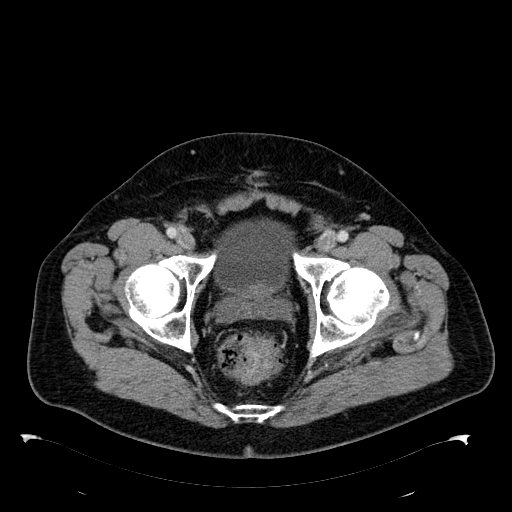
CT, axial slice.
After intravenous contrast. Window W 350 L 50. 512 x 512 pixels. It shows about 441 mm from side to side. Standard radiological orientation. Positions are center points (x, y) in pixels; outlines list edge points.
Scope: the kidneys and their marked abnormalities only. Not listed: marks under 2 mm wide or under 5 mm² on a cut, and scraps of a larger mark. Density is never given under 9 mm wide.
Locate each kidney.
The slice lies below the level of the kidneys, by about 18 cm; no kidney tissue is cut.
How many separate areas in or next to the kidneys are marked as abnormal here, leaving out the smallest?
None.